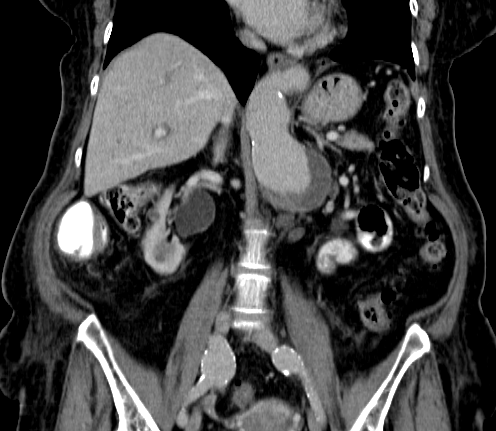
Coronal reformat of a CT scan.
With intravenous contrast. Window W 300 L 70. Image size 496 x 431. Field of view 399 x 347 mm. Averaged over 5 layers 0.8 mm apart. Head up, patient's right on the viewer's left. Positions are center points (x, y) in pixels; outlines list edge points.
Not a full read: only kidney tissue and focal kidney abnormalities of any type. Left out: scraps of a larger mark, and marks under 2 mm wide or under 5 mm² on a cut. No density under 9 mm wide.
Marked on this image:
Right kidney tissue: outline (171, 187) (172, 193) (166, 217) (166, 228) (168, 234) (167, 238) (169, 241) (180, 241) (185, 248) (185, 254) (183, 260) (176, 271) (172, 275) (163, 276) (155, 272) (145, 260) (143, 251) (143, 240) (152, 222) (159, 217) (160, 216) (157, 213) (159, 201). The left kidney is not seen on this cut.
Lesion of the right kidney, 12 x 11 mm, at center (152, 214); attenuation near 30 HU, hypodense to the adjacent parenchyma (105 HU).
Lesion of the right kidney, lower pole, 6 x 6 mm, at center (160, 258).